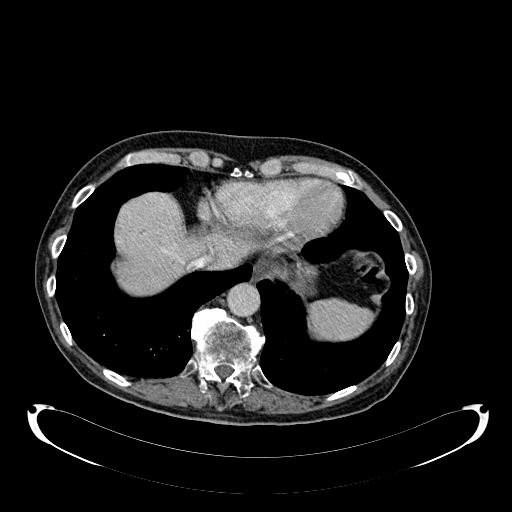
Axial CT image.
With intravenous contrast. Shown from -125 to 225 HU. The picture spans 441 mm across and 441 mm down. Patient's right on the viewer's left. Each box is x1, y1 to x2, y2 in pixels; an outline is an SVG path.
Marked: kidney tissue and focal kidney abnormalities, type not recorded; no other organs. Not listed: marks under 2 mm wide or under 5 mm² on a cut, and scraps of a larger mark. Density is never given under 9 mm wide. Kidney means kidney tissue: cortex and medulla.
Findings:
The slice lies above the level of the kidneys, by about 3 cm; no kidney tissue is cut.